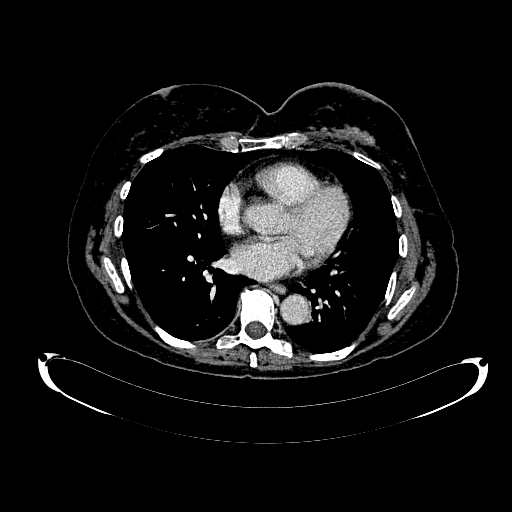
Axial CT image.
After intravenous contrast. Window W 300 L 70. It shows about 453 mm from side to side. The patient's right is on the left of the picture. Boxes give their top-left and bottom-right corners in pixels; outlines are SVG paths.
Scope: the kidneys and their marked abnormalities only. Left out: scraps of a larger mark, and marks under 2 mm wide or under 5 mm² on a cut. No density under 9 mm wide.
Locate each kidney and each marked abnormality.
The slice lies above the level of the kidneys, by about 11 cm; no kidney tissue is cut.